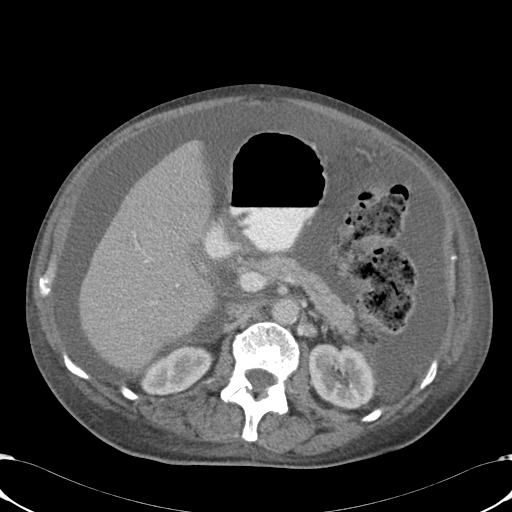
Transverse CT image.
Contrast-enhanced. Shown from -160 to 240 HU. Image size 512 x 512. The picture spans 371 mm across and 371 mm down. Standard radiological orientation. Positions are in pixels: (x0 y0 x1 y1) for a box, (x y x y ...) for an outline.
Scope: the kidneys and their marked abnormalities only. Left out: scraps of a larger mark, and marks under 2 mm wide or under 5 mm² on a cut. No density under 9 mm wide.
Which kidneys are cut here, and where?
Right kidney tissue: outline (181 348 204 349 211 356 211 364 206 373 201 376 199 381 196 382 190 388 186 389 185 391 178 393 169 393 168 395 152 395 151 393 145 392 142 389 142 380 144 379 146 370 161 357 165 357 169 355 171 352), at the level of its upper pole. Left kidney tissue: outline (327 344 335 348 351 347 359 351 368 360 372 369 372 395 366 403 357 408 342 407 326 400 316 389 310 374 310 352 311 354 313 350 318 346); the slice crosses its upper pole.
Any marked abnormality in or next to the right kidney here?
No. The right kidney shows no marked lesion here.
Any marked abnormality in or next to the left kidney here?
No. No lesion is recorded in the left kidney on this cut.